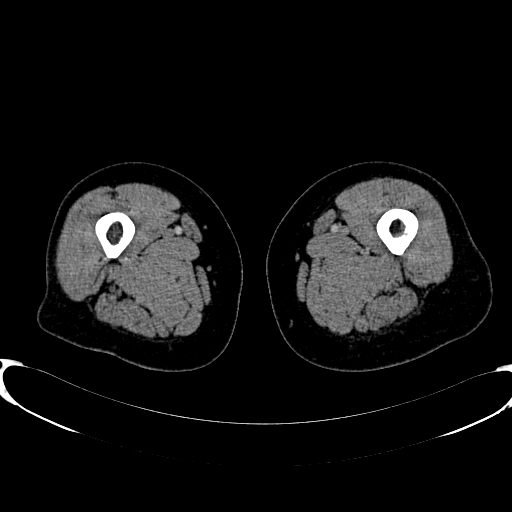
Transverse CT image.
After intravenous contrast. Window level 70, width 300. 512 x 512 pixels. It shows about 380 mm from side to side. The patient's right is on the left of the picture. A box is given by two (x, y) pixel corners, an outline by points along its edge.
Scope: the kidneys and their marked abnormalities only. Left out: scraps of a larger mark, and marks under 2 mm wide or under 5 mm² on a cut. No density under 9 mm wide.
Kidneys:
This slice is roughly 31 cm below the level of the kidneys and shows no kidney.